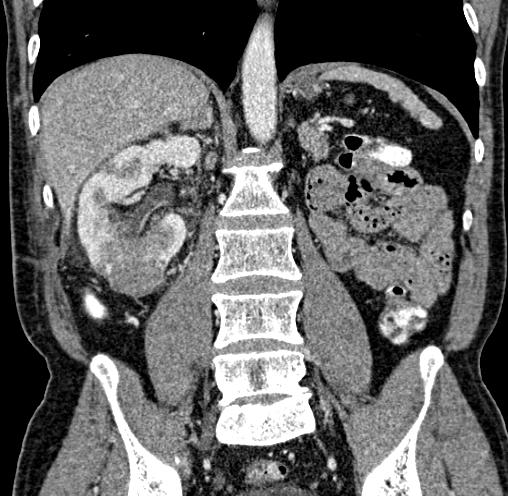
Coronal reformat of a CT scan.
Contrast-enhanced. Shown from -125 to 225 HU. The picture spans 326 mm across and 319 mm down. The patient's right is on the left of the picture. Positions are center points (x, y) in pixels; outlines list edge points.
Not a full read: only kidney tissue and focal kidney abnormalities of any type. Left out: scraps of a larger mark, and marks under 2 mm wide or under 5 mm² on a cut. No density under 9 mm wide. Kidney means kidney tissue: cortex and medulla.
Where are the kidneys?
Right kidney tissue: in two parts, outline (183, 138) (189, 138) (193, 140) (200, 147) (199, 158) (197, 162) (188, 168) (175, 166) (164, 162) (155, 164) (153, 166) (152, 180) (150, 182) (143, 183) (135, 187) (121, 198) (111, 201) (107, 204) (106, 208) (109, 213) (105, 216) (105, 219) (113, 227) (117, 224) (117, 234) (119, 236) (132, 236) (138, 238) (139, 241) (120, 240) (113, 243) (103, 244) (100, 250) (103, 253) (108, 254) (107, 258) (102, 258) (101, 260) (105, 264) (112, 264) (111, 269) (106, 270) (102, 265) (94, 267) (89, 254) (79, 241) (79, 234) (77, 229) (77, 211) (79, 209) (79, 198) (88, 180) (103, 168) (111, 159) (129, 146) (146, 147) (148, 145) (155, 145) (160, 142) (166, 142) (172, 139) and outline (167, 211) (173, 213) (177, 213) (183, 218) (186, 224) (186, 235) (184, 238) (184, 242) (182, 246) (172, 258) (164, 270) (161, 270) (160, 269) (164, 264) (164, 260) (162, 258) (162, 255) (169, 252) (169, 247) (176, 234) (176, 233) (171, 226) (162, 224) (161, 217). The left kidney is absent.
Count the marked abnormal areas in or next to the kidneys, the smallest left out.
One.
- The right kidney has a focal lesion of 57 by 44 mm, outline (154, 215) (160, 216) (163, 224) (173, 226) (176, 232) (174, 240) (170, 246) (169, 253) (164, 254) (162, 256) (162, 257) (164, 258) (164, 265) (161, 268) (161, 269) (165, 271) (162, 281) (159, 285) (157, 285) (154, 288) (153, 293) (149, 293) (144, 297) (134, 298) (132, 296) (115, 292) (114, 289) (110, 286) (106, 276) (97, 273) (96, 269) (98, 265) (104, 265) (107, 270) (109, 270) (112, 265) (111, 264) (104, 264) (100, 259) (106, 258) (108, 255) (100, 251) (102, 244) (112, 243) (118, 240) (140, 241) (148, 239) (149, 239) (145, 236) (145, 233) (151, 228) (149, 224); average density 70 HU, lower than the kidney tissue beside it (about 155 HU).